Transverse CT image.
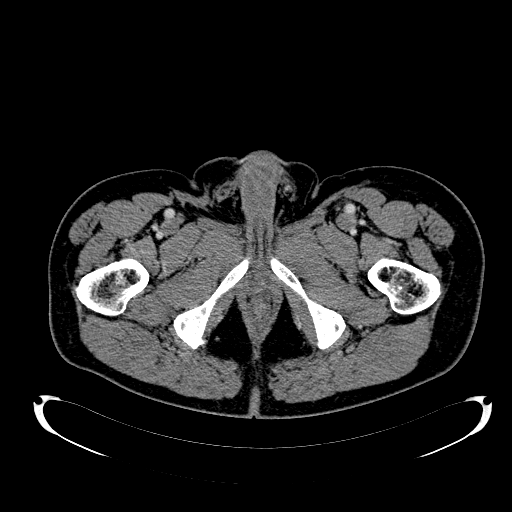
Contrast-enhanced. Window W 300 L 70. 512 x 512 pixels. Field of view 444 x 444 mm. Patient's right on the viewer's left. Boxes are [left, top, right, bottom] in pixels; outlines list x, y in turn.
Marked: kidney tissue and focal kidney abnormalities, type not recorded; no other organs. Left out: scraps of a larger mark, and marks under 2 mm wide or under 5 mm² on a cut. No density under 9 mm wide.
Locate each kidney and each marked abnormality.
No kidney is on this slice, which lies about 21 cm below the level of the kidneys.